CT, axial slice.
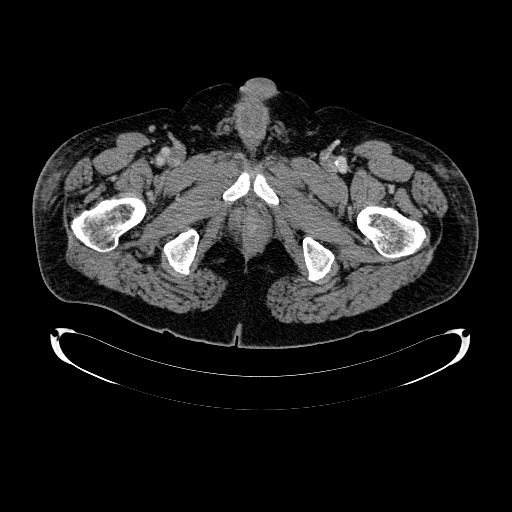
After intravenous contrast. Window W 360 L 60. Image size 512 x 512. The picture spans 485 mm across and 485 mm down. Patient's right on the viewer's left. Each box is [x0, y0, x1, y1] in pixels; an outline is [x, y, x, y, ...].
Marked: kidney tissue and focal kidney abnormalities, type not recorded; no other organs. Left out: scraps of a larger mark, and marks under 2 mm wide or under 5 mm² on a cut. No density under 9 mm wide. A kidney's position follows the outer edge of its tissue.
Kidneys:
This slice is roughly 20 cm below the level of the kidneys and shows no kidney.